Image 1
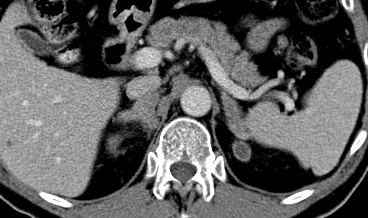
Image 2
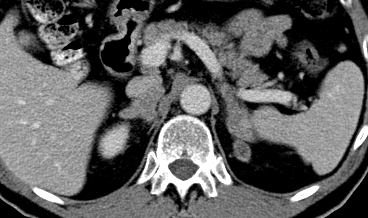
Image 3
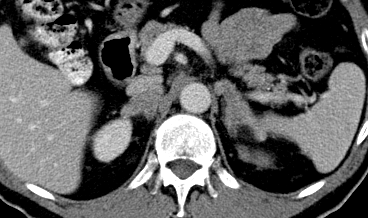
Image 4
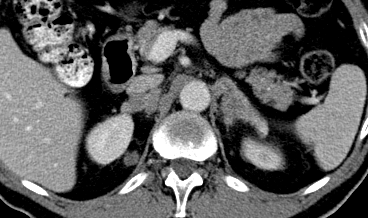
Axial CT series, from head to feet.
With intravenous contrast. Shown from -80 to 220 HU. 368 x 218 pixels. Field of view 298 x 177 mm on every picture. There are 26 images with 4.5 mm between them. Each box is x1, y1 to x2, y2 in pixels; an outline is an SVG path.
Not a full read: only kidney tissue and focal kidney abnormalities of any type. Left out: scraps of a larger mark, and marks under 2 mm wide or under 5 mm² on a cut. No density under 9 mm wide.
The right kidney comes into view on image 1. Left kidney: first seen on image 3. On image 3, right kidney x1=92 y1=118 x2=133 y2=162 and left kidney x1=250 y1=151 x2=273 y2=168. Images 1 to 4: no focal abnormality recorded.
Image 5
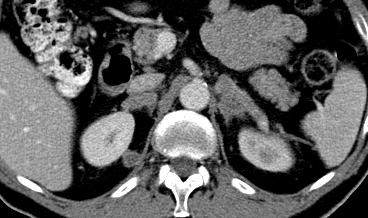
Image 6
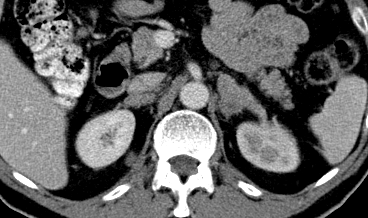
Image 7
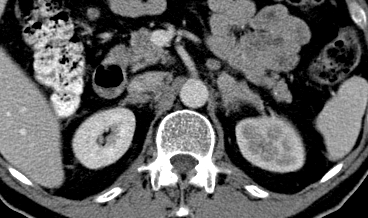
On image 5, right kidney x1=78 y1=111 x2=137 y2=169 and left kidney x1=237 y1=126 x2=296 y2=173. No focal abnormality is marked on images 5 to 7.
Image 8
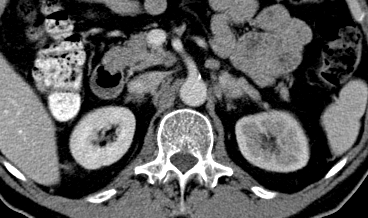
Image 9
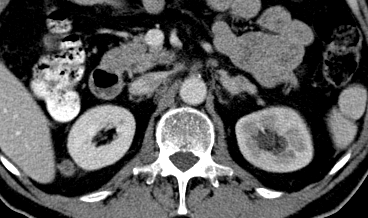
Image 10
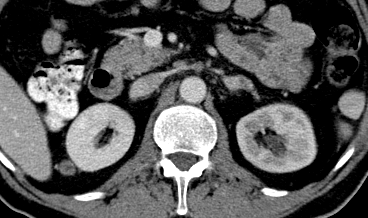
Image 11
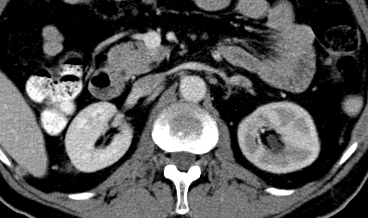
Image 8: right kidney x1=68 y1=105 x2=138 y2=171 and left kidney x1=233 y1=109 x2=311 y2=175. No focal abnormality is marked on images 8 to 11.
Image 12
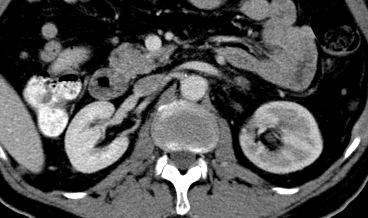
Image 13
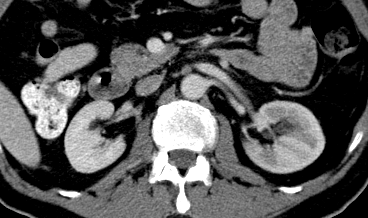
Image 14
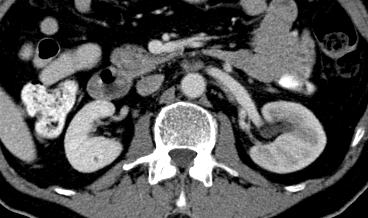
Image 13: right kidney x1=62 y1=98 x2=127 y2=175 and left kidney x1=241 y1=99 x2=327 y2=176. Focal abnormality of the right kidney, seen on image 14, x1=92 y1=156 x2=99 y2=163; under 5 mm on this cut.
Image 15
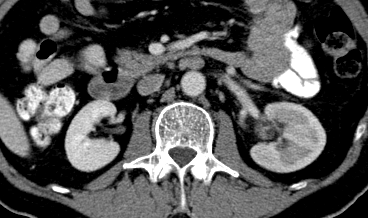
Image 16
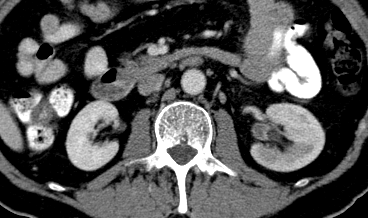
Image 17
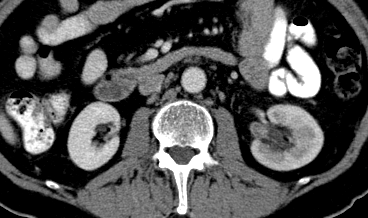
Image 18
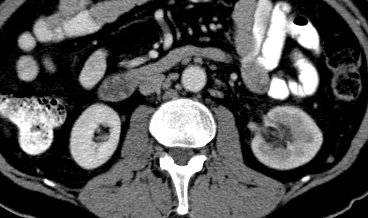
Image 16: right kidney x1=64 y1=99 x2=121 y2=173 and left kidney outline M282 102L300 105L306 108L320 122L325 132V145L321 153L317 156V158L310 164L304 166L303 168L290 172H278L276 170L268 169L265 166L257 163L250 154L251 145L255 143H262L268 145L269 147L277 148L280 150H284L293 143L287 137L284 127L279 125L278 123H273L269 121L267 117L266 111L269 105L281 104Z. Lesion in the left renal pelvis, 1.3 x 1.2 cm, seen from image 15 to 18; on image 16 it is at x1=253 y1=122 x2=269 y2=139; about 45 HU inside, hypodense to the adjacent parenchyma (75 HU).
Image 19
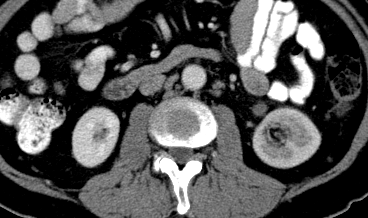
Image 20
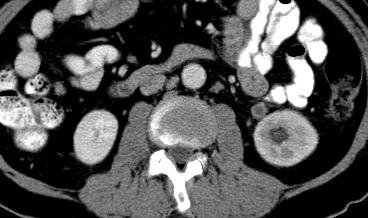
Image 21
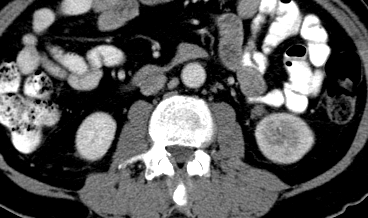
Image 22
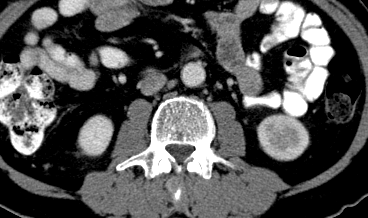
Image 19: right kidney x1=71 y1=105 x2=122 y2=169 and left kidney x1=250 y1=105 x2=323 y2=170.
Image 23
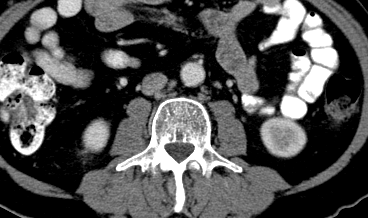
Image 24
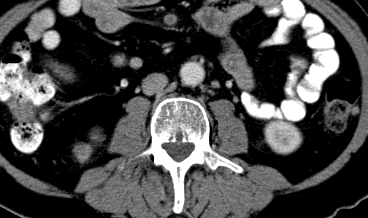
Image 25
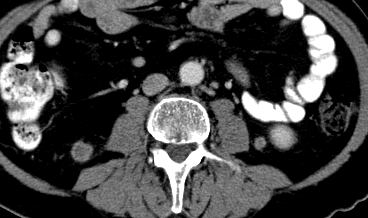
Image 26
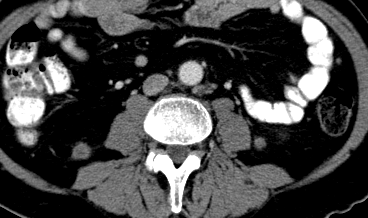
On image 23, right kidney x1=82 y1=118 x2=111 y2=152 and left kidney x1=259 y1=115 x2=310 y2=160. No focal abnormality is marked on images 23 to 26. The right kidney ends on image 23. Left kidney: last seen on image 25.
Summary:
Right kidney: about 10.5 cm long, about 130 mL of kidney tissue, one marked focal abnormality.
The left kidney measures about 11 cm from pole to pole (tissue volume about 180 mL), with one marked focal abnormality.